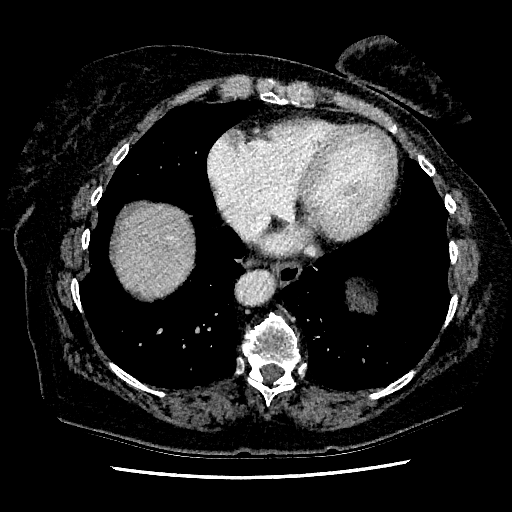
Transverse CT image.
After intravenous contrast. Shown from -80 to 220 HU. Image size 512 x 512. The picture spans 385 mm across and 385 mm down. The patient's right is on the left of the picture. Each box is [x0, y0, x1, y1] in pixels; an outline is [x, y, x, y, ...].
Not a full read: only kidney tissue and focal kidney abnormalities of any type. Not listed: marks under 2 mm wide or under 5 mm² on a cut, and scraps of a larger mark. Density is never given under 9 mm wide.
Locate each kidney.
No kidney is on this slice, which lies less than 3 cm above the level of the kidneys.
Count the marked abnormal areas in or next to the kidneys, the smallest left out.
None.